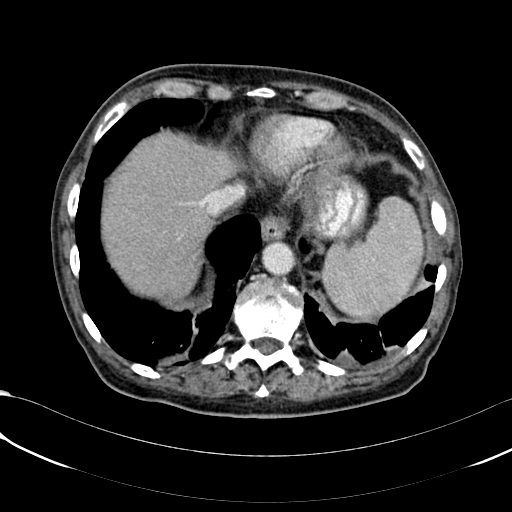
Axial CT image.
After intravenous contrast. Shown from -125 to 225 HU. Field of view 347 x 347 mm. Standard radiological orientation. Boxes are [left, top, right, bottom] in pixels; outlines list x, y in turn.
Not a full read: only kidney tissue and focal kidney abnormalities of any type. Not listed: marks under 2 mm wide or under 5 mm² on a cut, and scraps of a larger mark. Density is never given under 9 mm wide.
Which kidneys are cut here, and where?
This slice is about 3 cm above the level of the kidneys and shows no kidney.
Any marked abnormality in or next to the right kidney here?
No.
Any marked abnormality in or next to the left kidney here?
No.